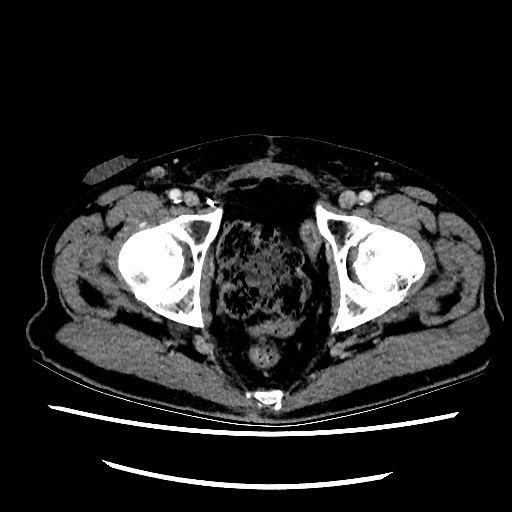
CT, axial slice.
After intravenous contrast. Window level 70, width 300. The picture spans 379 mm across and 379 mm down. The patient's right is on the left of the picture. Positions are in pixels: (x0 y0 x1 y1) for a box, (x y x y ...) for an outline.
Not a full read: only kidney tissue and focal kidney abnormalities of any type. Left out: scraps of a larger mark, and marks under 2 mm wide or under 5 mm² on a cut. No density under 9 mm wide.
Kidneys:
No kidney is on this slice, which lies roughly 18 cm below the level of the kidneys.